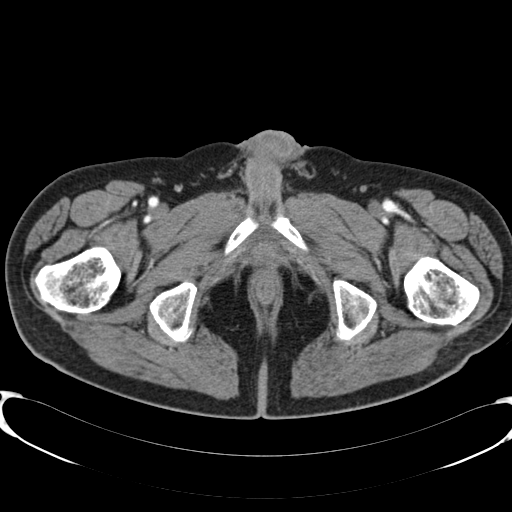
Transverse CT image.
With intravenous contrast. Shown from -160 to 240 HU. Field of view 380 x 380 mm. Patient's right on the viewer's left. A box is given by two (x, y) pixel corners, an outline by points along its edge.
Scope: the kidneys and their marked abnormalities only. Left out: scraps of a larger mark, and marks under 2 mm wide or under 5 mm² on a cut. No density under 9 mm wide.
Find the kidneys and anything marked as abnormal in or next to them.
No kidney is on this slice, which lies roughly 24 cm below the level of the kidneys.